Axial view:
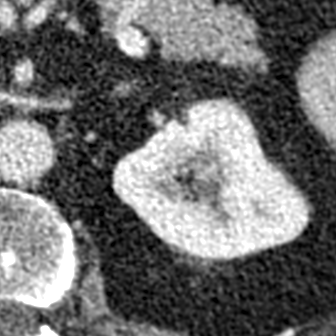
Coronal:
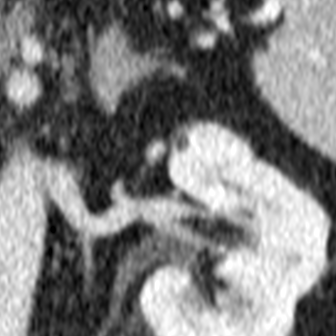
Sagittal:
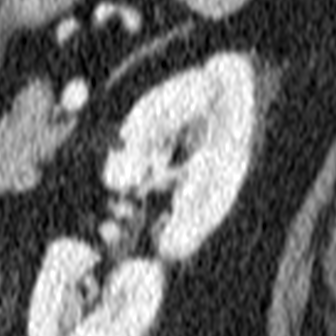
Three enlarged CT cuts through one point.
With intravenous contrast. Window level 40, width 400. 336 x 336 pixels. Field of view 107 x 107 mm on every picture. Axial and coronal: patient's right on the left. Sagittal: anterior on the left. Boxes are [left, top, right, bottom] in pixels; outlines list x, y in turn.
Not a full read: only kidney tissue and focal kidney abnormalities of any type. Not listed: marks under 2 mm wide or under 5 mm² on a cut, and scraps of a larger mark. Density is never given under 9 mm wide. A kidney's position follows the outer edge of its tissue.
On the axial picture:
Left kidney [110, 99, 312, 264].
Focal abnormality of the left kidney, at [174, 109, 190, 128]; under 5 mm on this cut.
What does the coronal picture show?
Left kidney [136, 121, 332, 335] (cut off by the picture's edge).
- Left renal focal abnormality, at [175, 136, 190, 154]; smaller than 5 mm in this plane.
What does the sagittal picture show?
Left kidney tissue: in two parts, outline [64, 239, 79, 239, 84, 245, 92, 248, 94, 257, 93, 267, 84, 276, 80, 288, 83, 306, 87, 310, 93, 308, 102, 300, 108, 281, 128, 261, 154, 260, 159, 262, 162, 268, 163, 287, 160, 306, 140, 335, 29, 335, 29, 309, 32, 297, 36, 292, 41, 267, 48, 256, 51, 244] and outline [223, 53, 240, 54, 248, 62, 253, 75, 255, 123, 247, 168, 239, 193, 234, 198, 229, 211, 222, 217, 219, 223, 191, 252, 184, 256, 164, 256, 160, 251, 159, 243, 166, 216, 175, 211, 173, 208, 173, 188, 170, 185, 162, 185, 155, 181, 140, 181, 128, 189, 113, 189, 108, 185, 105, 178, 108, 159, 111, 154, 121, 152, 124, 149, 125, 145, 122, 140, 122, 133, 129, 116, 143, 97, 165, 85, 175, 77, 182, 75, 189, 69, 205, 66, 211, 58, 219, 57] (cut off by the picture's edge).
Focal abnormality of the left kidney, at [110, 136, 127, 154]; smaller than 5 mm in this plane.
Axial [174, 109, 190, 128], coronal [175, 136, 190, 154] and sagittal [110, 136, 127, 154] show the same focal abnormality: left kidney, anterior part, at the junction of the interpolar region and upper pole.